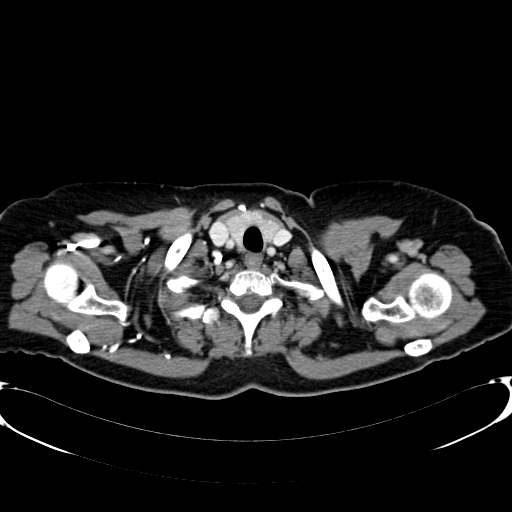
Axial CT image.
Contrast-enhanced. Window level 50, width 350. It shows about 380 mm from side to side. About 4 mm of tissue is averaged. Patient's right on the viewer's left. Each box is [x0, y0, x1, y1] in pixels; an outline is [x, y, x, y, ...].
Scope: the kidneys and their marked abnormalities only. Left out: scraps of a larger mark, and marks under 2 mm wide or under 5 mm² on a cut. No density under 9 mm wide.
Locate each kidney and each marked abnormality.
The slice lies above the level of the kidney, by roughly 27 cm; no kidney tissue is cut.